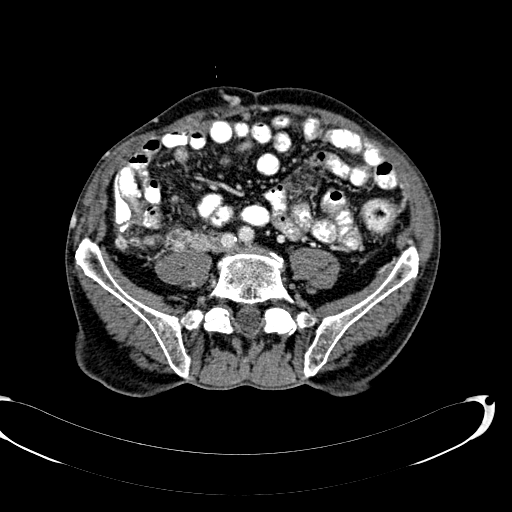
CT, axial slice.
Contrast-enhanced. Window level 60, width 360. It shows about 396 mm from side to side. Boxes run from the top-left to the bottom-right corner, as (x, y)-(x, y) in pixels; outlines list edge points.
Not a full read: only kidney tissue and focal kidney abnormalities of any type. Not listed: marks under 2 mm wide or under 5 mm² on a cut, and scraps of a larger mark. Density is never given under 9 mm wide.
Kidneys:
This slice is roughly 4 cm below the level of the kidney and shows no kidney.